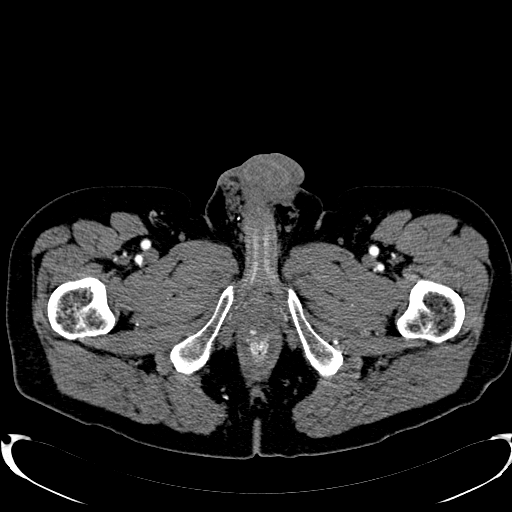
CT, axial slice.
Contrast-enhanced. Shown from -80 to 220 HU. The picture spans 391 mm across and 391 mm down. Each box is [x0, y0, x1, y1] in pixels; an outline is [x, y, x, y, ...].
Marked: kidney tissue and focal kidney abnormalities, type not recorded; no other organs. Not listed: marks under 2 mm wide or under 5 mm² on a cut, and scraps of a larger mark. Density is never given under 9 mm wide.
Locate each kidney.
The slice lies below the level of the kidney, by roughly 22 cm; no kidney tissue is cut.
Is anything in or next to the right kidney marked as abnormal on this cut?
No.
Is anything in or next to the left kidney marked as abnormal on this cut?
No.